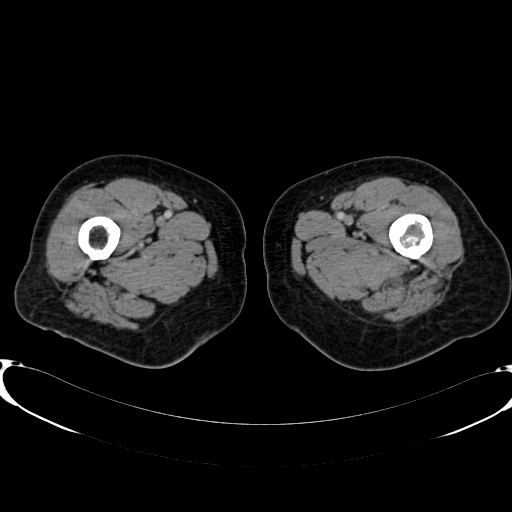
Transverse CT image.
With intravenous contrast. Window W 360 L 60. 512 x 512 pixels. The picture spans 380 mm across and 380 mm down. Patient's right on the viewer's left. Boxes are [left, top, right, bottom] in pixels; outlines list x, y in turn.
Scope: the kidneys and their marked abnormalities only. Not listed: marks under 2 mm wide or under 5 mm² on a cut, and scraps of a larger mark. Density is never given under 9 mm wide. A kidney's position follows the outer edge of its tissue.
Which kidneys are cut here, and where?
The slice lies below the level of the kidneys, by about 26 cm; no kidney tissue is cut.
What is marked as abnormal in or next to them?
None.